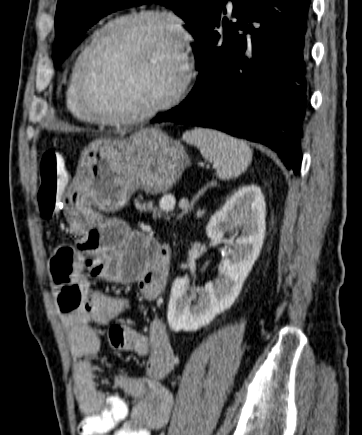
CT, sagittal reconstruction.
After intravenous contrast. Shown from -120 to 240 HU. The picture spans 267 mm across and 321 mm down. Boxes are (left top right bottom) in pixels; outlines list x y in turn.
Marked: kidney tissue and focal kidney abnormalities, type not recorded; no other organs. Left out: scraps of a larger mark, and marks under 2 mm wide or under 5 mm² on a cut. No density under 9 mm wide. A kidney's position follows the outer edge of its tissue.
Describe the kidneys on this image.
Left kidney (165 181 269 335).
No lesion is recorded in the left kidney on this cut.